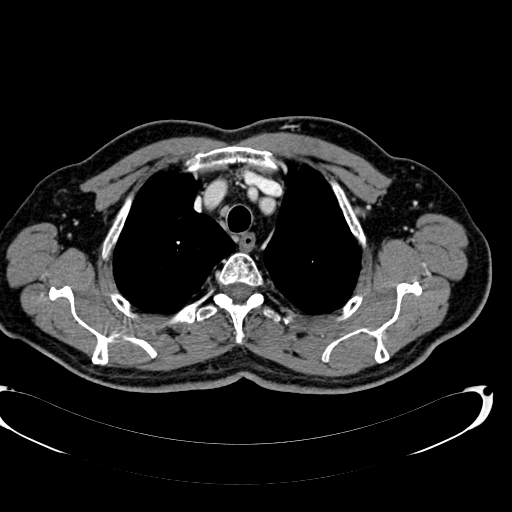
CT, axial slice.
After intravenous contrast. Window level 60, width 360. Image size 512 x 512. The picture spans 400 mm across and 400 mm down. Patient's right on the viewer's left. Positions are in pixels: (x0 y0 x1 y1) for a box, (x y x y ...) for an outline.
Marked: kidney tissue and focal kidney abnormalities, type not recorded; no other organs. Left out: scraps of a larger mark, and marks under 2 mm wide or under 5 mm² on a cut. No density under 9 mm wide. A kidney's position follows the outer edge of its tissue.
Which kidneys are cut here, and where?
The slice lies above the level of the kidney, by about 25 cm; no kidney tissue is cut.
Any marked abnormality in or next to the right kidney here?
No.
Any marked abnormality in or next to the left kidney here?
No.